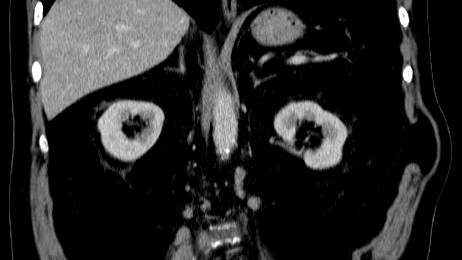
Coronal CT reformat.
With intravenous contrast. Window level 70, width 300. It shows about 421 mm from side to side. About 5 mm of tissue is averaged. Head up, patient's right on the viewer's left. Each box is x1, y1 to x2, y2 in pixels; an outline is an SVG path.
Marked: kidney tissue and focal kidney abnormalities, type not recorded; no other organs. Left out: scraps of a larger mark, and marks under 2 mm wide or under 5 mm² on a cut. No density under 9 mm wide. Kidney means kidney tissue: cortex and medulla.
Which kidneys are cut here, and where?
Right kidney tissue: outline M119 100L146 101L153 104H157L164 114L163 127L156 142L149 150L134 161H122L117 157L111 155L103 146L101 133L98 127V119L110 105Z. Left kidney tissue: outline M297 101L316 102L324 110L332 114H335L343 122L348 130V135L343 145L342 159L330 168H309L304 161L305 155L313 151L324 139V135L321 128L315 127L314 121L302 118L297 119L295 121L297 131L292 143L279 136L275 130L274 120L277 115L285 106Z.
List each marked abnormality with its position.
No lesion is recorded in either kidney on this cut.